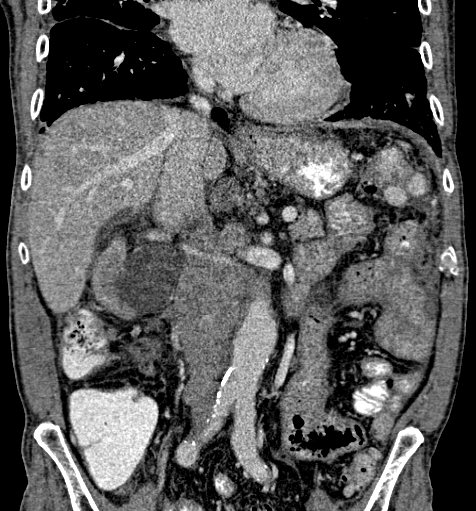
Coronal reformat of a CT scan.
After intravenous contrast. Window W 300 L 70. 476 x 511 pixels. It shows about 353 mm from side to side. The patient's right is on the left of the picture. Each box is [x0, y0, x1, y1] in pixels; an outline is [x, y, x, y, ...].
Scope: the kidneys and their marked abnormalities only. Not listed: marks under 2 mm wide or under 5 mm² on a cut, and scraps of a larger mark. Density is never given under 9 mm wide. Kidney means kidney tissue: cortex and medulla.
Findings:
Right kidney tissue: outline [113, 239, 124, 239, 126, 242, 126, 259, 124, 270, 118, 280, 118, 288, 121, 292, 121, 296, 126, 304, 126, 307, 130, 312, 133, 313, 133, 319, 131, 321, 122, 321, 116, 316, 107, 312, 102, 307, 101, 304, 95, 299, 94, 293, 91, 288, 91, 274, 93, 271, 94, 262, 98, 255, 104, 249, 107, 242]. The left kidney is not seen on this cut.
No lesion is recorded in the right kidney on this cut.